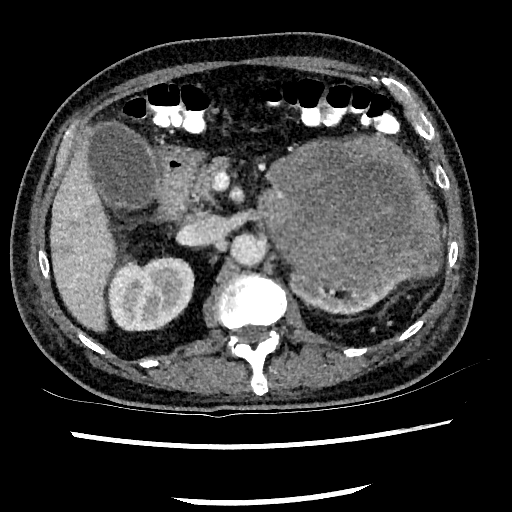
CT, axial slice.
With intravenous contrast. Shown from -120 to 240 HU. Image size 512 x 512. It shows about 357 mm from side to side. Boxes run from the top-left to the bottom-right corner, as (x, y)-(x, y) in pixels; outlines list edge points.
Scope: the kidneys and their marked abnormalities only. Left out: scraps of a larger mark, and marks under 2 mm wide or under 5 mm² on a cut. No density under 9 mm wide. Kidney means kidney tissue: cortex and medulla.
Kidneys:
Right kidney tissue: outline (168, 258) (174, 258) (175, 260) (181, 260) (183, 262) (186, 262) (191, 268) (192, 273) (194, 274) (194, 291) (192, 292) (191, 301) (186, 306) (185, 310) (174, 320) (170, 321) (166, 326) (162, 328) (157, 328) (156, 330) (131, 331) (120, 327) (113, 318) (112, 309) (110, 308) (110, 285) (112, 284) (112, 280) (115, 277) (116, 272) (128, 262) (135, 262) (139, 267) (144, 268) (146, 265) (150, 264) (153, 261) (167, 260); the slice crosses its upper pole. Left kidney tissue: outline (292, 268) (299, 276) (310, 282) (324, 288) (337, 291) (366, 294) (384, 287) (393, 287) (385, 299) (374, 306) (369, 307) (369, 309) (364, 309) (364, 311) (357, 312) (357, 314) (329, 314) (300, 299) (295, 295) (291, 288) (289, 275).
- The left kidney has a focal lesion of 139 mm, outline (356, 135) (382, 136) (383, 138) (395, 143) (409, 156) (415, 171) (434, 206) (436, 218) (438, 221) (441, 267) (437, 274) (430, 277) (420, 277) (410, 279) (404, 282) (399, 282) (394, 286) (385, 287) (367, 294) (326, 289) (315, 285) (298, 276) (293, 269) (294, 265) (292, 260) (264, 228) (260, 219) (258, 197) (264, 189) (269, 188) (271, 186) (268, 179) (269, 167) (277, 160) (297, 152) (301, 147) (308, 143) (328, 138) (340, 138) (343, 136); about 50 HU inside.
No focal abnormality is marked in the right kidney on this image.